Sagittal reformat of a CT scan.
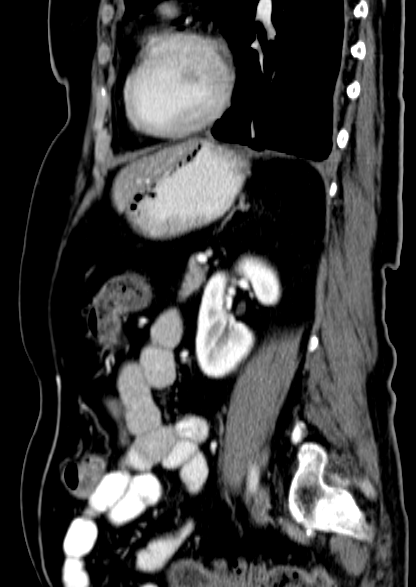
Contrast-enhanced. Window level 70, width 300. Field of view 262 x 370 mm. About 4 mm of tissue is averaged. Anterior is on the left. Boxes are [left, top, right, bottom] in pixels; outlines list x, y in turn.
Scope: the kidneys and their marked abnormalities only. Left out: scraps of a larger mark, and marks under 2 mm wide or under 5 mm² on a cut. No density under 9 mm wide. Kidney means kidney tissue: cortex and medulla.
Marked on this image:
Left kidney tissue: in two parts, outline [218, 273, 222, 273, 226, 276, 222, 301, 223, 314, 232, 323, 238, 322, 246, 324, 245, 326, 252, 336, 251, 344, 248, 350, 242, 359, 230, 371, 222, 376, 211, 376, 206, 373, 199, 363, 195, 349, 195, 340, 198, 331, 198, 319, 203, 295, 205, 293, 209, 281, 212, 279, 213, 276] and outline [243, 260, 258, 261, 266, 265, 273, 272, 278, 281, 279, 290, 279, 299, 274, 304, 266, 305, 257, 298, 252, 280, 243, 275, 243, 271, 240, 268].
No abnormality is recorded in the left kidney on this cut.